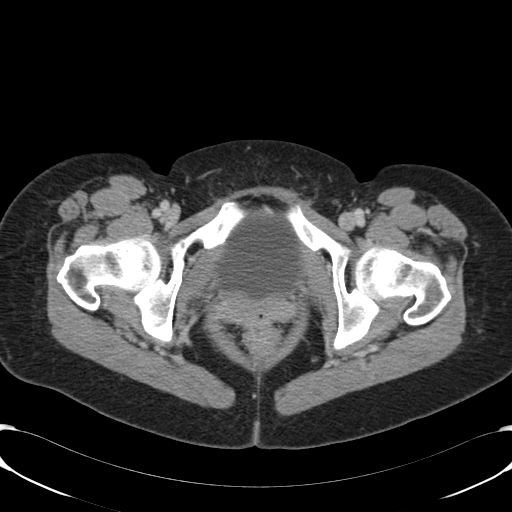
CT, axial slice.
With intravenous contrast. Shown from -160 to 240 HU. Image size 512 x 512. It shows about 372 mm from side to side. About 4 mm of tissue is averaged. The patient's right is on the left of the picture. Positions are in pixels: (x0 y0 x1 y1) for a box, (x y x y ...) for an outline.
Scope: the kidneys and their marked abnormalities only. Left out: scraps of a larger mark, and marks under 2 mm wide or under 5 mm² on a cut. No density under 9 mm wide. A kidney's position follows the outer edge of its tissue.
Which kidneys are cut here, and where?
The slice lies below the level of the kidneys, by roughly 17 cm; no kidney tissue is cut.
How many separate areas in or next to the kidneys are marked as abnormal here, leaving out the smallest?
None.